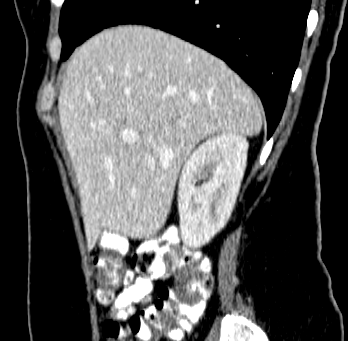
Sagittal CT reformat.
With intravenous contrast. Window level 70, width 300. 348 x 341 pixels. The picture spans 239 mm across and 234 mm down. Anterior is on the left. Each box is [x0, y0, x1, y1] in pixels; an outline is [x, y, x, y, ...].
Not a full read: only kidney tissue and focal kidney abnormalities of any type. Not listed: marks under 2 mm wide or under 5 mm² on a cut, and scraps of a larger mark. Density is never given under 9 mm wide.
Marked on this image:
Right kidney tissue: [176, 131, 249, 251].
No focal abnormality is marked in the right kidney on this image.